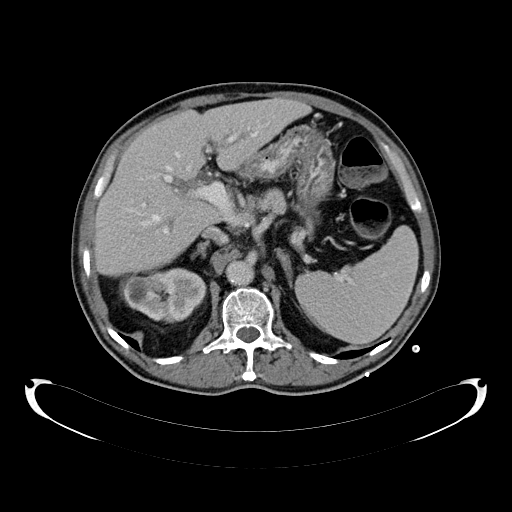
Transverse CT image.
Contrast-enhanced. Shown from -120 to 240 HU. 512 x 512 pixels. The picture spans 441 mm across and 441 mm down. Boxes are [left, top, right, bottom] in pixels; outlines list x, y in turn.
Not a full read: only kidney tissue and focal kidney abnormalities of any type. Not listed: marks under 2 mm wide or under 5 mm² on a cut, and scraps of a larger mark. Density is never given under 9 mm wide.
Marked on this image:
Right kidney tissue: outline [173, 269, 188, 270, 192, 273, 197, 274, 205, 282, 206, 295, 199, 308, 196, 311, 194, 311, 190, 316, 180, 321, 171, 320, 168, 317, 165, 317, 162, 319, 150, 319, 143, 313, 137, 312, 126, 301, 124, 287, 125, 282, 128, 278, 134, 275, 140, 276, 134, 280, 132, 283, 130, 283, 128, 286, 130, 300, 133, 303, 139, 304, 141, 300, 143, 300, 146, 297, 148, 292, 147, 284, 143, 276, 149, 276]. No left kidney on this image.
27 x 11 mm abnormality of the right kidney, at [117, 274, 133, 308]; mean about 5 HU, lower than the kidney tissue beside it (about 90 HU). Abnormality of the right kidney, lateral part, 23 x 18 mm, at [127, 277, 149, 305]; average density 20 HU, hypodense to the adjacent parenchyma (80 HU). 6 x 3 mm abnormality of the right kidney, posterior part, at [158, 319, 167, 326].